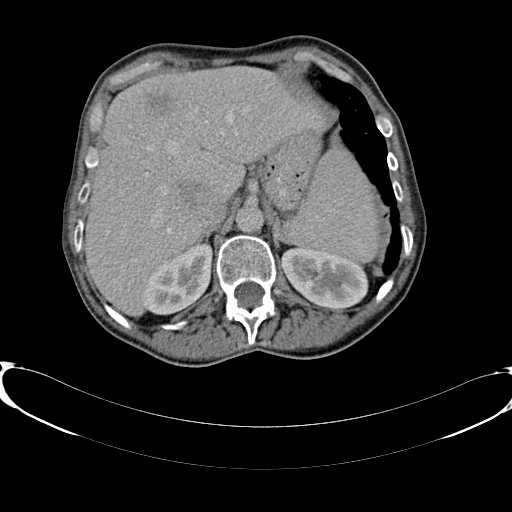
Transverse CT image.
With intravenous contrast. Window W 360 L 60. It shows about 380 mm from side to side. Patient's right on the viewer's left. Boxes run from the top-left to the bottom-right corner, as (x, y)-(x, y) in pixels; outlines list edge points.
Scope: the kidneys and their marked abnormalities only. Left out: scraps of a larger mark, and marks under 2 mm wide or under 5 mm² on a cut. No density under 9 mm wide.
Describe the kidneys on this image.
Right kidney tissue: (141, 242)-(214, 317), cut through its upper third. Left kidney tissue: (280, 247)-(369, 310), cut through its upper third.
No focal abnormality is marked in either kidney on this image.